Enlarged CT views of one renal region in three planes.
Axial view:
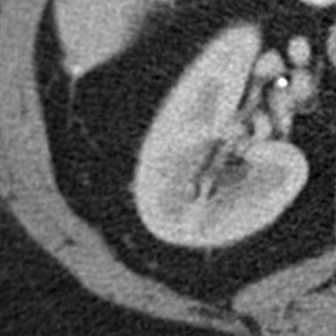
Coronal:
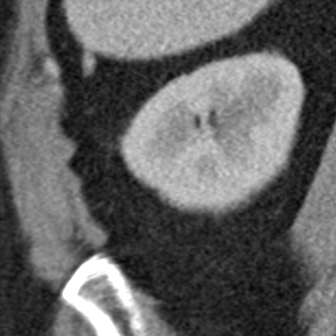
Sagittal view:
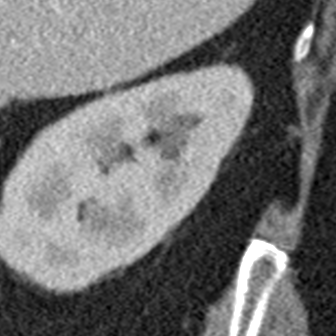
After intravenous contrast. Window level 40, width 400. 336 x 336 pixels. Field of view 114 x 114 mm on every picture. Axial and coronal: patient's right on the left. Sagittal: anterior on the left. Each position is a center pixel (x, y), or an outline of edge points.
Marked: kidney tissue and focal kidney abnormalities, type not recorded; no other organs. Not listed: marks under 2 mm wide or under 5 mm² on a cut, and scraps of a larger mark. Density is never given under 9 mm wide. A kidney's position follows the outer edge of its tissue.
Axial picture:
Right kidney tissue: outline (234, 25) (255, 25) (259, 31) (259, 50) (253, 59) (248, 72) (248, 77) (230, 113) (228, 123) (224, 127) (222, 136) (219, 141) (206, 152) (202, 158) (202, 162) (198, 166) (195, 184) (203, 195) (212, 197) (217, 196) (232, 186) (245, 172) (246, 159) (249, 153) (261, 143) (284, 143) (293, 149) (302, 152) (307, 157) (307, 180) (280, 214) (263, 227) (250, 233) (241, 242) (230, 242) (223, 245) (195, 245) (189, 242) (168, 242) (165, 240) (158, 240) (151, 234) (150, 229) (143, 221) (140, 214) (140, 200) (136, 193) (138, 160) (147, 144) (149, 131) (153, 127) (165, 104) (173, 96) (178, 82) (193, 67) (195, 61) (204, 53) (219, 34).
No focal abnormality is marked in the right kidney on this image.
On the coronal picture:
Right kidney tissue: outline (259, 52) (273, 52) (283, 56) (295, 66) (303, 83) (302, 103) (298, 112) (296, 127) (292, 134) (292, 144) (285, 156) (281, 168) (248, 197) (221, 210) (194, 210) (179, 203) (167, 200) (134, 172) (129, 162) (121, 154) (120, 146) (122, 140) (128, 134) (146, 103) (170, 82) (201, 66) (218, 61) (229, 61).
No focal abnormality is marked in the right kidney on this image.
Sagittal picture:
Right kidney tissue: outline (210, 66) (230, 67) (249, 77) (253, 83) (253, 100) (243, 120) (234, 148) (214, 176) (200, 201) (193, 210) (152, 249) (141, 257) (104, 272) (85, 287) (69, 293) (58, 292) (44, 286) (21, 270) (12, 266) (0, 255) (0, 209) (5, 198) (6, 187) (10, 175) (50, 127) (68, 117) (83, 105) (92, 101) (116, 92) (137, 87) (162, 76).
No abnormality is recorded in the right kidney on this cut.